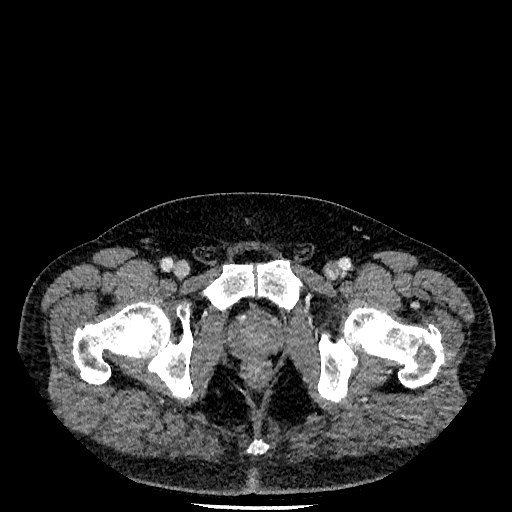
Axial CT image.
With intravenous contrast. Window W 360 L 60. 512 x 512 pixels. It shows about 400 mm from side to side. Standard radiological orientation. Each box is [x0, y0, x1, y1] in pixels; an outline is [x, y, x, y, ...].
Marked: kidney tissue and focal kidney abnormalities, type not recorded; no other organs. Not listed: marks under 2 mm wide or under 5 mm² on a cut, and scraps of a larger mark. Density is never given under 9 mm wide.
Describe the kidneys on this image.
The slice lies below the level of the kidney, by about 18 cm; no kidney tissue is cut.